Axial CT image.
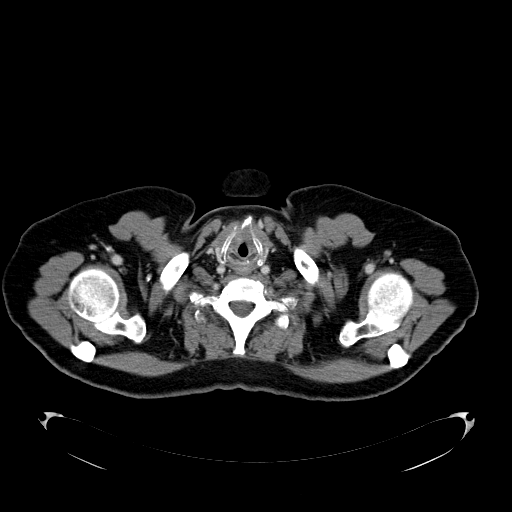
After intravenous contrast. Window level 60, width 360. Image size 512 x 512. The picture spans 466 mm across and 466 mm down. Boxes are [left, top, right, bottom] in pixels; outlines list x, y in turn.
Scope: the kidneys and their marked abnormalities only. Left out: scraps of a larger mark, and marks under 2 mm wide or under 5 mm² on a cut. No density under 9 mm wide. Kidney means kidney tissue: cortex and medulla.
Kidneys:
This slice is about 31 cm above the level of the kidneys and shows no kidney.